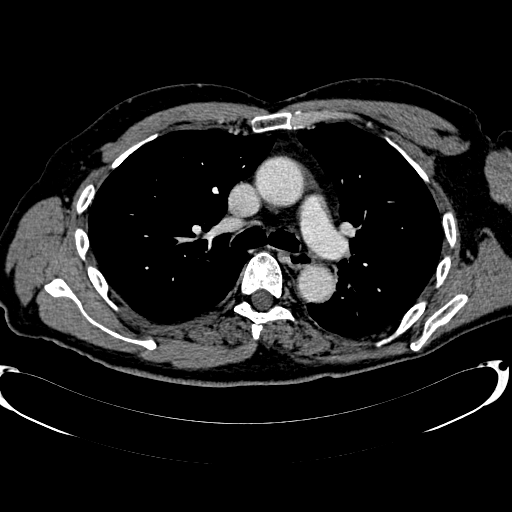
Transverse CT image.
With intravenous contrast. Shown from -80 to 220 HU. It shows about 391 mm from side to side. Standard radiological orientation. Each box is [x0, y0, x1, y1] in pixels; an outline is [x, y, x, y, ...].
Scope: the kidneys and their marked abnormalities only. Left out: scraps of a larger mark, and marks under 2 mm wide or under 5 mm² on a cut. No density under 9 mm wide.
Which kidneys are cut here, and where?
This slice is about 18 cm above the level of the kidneys and shows no kidney.
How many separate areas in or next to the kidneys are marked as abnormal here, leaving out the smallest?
None.